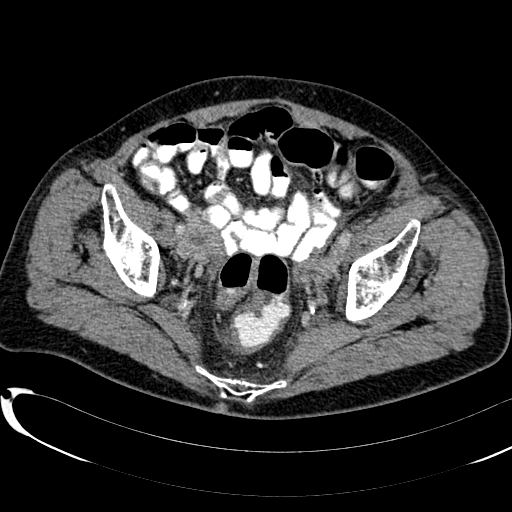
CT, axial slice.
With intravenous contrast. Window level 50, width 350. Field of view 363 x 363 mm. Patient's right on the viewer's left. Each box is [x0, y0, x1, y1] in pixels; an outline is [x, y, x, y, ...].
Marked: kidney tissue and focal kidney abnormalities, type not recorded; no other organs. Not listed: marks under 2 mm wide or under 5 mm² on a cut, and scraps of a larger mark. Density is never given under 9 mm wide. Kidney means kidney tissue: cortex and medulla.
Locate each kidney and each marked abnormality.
The slice lies below the level of the kidneys, by roughly 9 cm; no kidney tissue is cut.